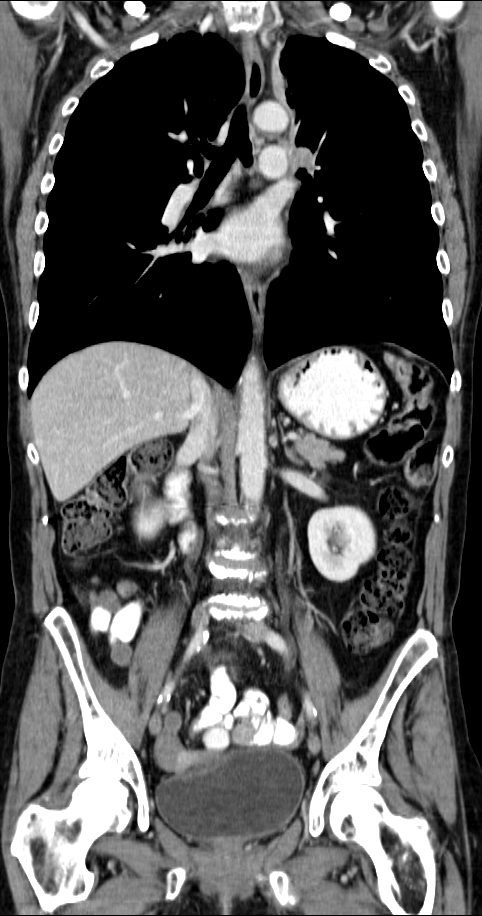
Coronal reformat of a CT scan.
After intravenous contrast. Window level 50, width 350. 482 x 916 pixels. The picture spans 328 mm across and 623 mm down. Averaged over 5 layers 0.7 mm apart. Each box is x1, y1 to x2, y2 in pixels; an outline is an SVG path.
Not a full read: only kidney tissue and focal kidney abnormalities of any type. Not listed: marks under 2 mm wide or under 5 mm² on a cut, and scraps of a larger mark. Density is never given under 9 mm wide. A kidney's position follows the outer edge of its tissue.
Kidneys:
Right kidney x1=134 y1=501 x2=168 y2=539. The left renal parenchyma is at x1=306 y1=505 x2=378 y2=585.
No focal lesion is recorded in either kidney on this cut.